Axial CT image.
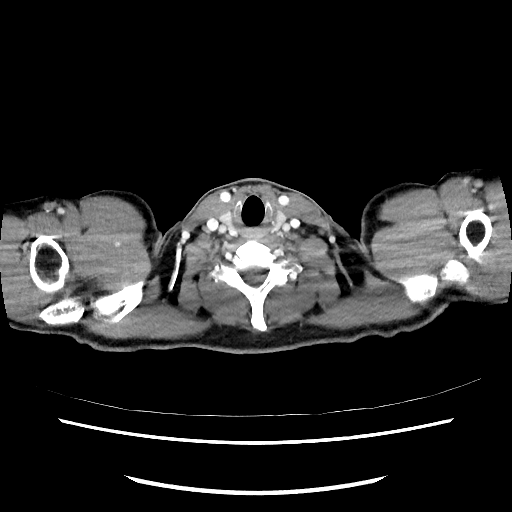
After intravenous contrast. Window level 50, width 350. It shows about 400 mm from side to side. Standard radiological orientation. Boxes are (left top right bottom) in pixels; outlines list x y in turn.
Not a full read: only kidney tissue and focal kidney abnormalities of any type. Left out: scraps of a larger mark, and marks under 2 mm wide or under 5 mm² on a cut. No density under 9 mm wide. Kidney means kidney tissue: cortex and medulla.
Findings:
This slice is about 31 cm above the level of the kidneys and shows no kidney.